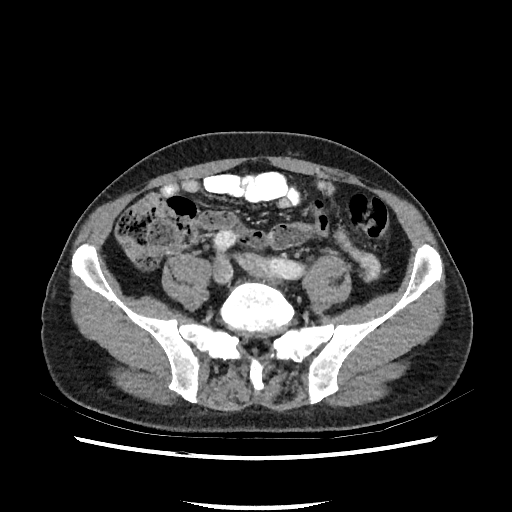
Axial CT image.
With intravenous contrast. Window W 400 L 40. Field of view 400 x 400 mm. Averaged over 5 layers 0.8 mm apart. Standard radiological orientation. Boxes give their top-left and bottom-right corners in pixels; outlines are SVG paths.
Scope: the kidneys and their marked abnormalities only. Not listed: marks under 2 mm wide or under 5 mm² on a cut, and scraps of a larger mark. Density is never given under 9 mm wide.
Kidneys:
The slice lies below the level of the kidneys, by roughly 8 cm; no kidney tissue is cut.